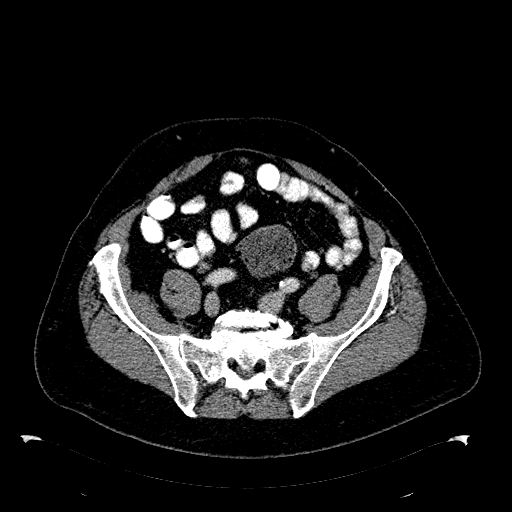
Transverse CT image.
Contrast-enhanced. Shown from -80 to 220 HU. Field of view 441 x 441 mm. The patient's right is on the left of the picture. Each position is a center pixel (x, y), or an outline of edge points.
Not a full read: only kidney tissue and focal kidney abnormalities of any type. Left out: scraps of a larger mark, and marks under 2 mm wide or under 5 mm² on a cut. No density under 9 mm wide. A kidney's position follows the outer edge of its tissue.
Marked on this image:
No kidney is on this slice, which lies about 9 cm below the level of the kidneys.